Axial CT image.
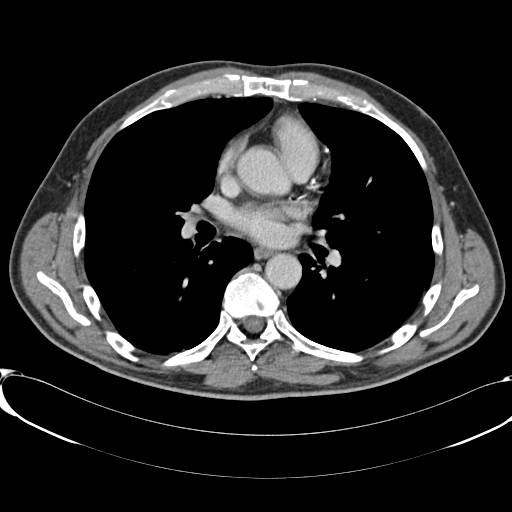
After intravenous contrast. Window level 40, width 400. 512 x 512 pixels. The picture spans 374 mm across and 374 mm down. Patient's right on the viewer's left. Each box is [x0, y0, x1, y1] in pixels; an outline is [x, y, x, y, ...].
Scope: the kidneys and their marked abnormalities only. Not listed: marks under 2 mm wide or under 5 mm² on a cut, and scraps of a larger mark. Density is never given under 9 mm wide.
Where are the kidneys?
The slice lies above the level of the kidneys, by about 12 cm; no kidney tissue is cut.
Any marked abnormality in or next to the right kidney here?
No.
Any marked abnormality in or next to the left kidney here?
No.